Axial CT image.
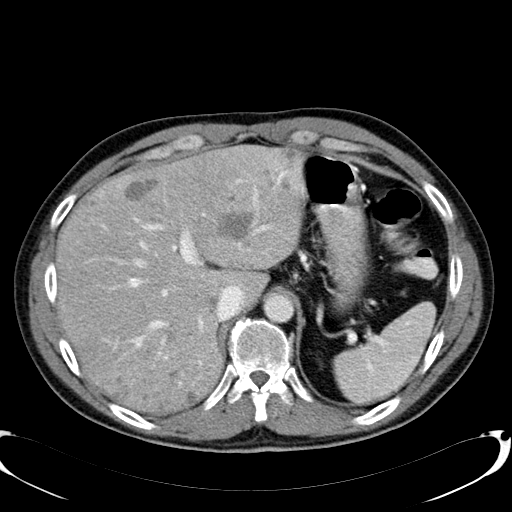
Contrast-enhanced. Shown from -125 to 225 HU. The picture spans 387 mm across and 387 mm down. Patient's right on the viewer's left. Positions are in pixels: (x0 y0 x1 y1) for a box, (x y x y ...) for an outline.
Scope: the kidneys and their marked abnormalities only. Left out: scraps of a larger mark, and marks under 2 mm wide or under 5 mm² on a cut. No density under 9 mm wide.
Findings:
No kidney is on this slice, which lies less than 3 cm above the level of the kidney.